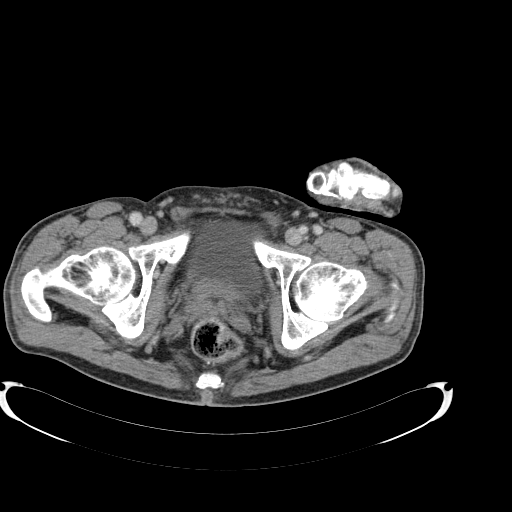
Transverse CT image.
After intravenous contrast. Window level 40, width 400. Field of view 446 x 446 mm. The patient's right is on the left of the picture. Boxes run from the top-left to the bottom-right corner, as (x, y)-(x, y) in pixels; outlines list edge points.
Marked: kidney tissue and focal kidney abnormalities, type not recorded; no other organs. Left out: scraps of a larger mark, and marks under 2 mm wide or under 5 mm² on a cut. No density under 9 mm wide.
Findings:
The slice lies below the level of the kidneys, by roughly 17 cm; no kidney tissue is cut.